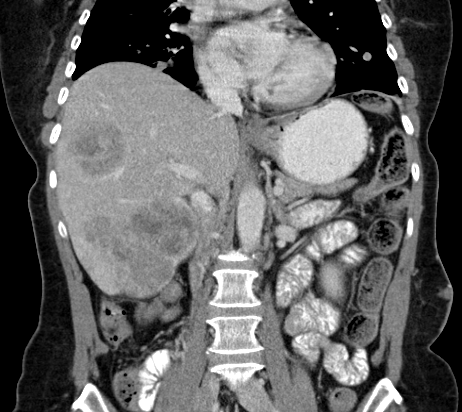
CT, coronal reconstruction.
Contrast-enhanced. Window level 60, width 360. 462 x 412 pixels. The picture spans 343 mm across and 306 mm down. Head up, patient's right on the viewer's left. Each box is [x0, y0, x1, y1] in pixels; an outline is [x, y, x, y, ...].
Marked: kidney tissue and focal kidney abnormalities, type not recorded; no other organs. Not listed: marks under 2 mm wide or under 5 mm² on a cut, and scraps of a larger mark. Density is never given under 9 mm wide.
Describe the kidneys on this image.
The right kidney is not seen on this cut. Left kidney tissue: [319, 260, 346, 300].
No focal abnormality is recorded in the left kidney on this cut.